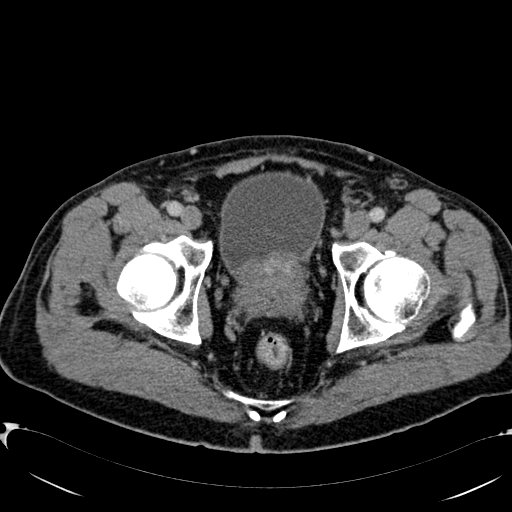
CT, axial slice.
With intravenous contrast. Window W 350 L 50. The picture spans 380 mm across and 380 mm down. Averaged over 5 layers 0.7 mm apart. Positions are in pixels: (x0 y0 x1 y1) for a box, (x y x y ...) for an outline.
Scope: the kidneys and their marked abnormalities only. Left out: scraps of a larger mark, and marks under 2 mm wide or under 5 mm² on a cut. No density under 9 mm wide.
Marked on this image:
This slice is roughly 17 cm below the level of the kidney and shows no kidney.